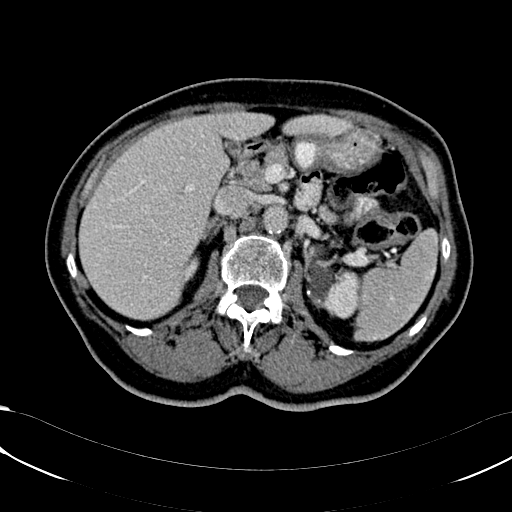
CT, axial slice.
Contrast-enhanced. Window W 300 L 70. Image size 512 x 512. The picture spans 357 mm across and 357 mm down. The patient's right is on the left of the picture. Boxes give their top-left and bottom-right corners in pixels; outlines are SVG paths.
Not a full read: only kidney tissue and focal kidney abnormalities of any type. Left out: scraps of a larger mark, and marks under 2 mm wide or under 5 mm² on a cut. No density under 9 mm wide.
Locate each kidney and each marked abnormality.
The right renal parenchyma is at x1=182 y1=259 x2=200 y2=285. Left kidney x1=322 y1=271 x2=362 y2=320; the slice crosses its upper third.
No focal abnormality is marked in either kidney on this image.